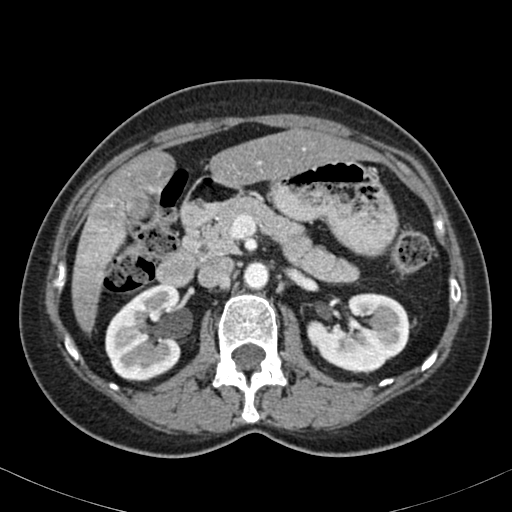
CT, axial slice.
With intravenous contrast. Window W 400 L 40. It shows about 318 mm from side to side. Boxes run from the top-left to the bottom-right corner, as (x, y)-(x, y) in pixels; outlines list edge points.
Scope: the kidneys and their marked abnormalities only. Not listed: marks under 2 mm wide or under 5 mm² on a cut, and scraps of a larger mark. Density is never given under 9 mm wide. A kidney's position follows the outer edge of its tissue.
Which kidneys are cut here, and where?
Right kidney (103, 283)-(183, 382), at the level of its middle third. The left renal parenchyma is at (305, 291)-(411, 373), at the level of its middle third.
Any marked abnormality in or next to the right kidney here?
No. The right kidney shows no marked lesion here.
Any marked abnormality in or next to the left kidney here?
No. No focal abnormality is marked in the left kidney on this image.